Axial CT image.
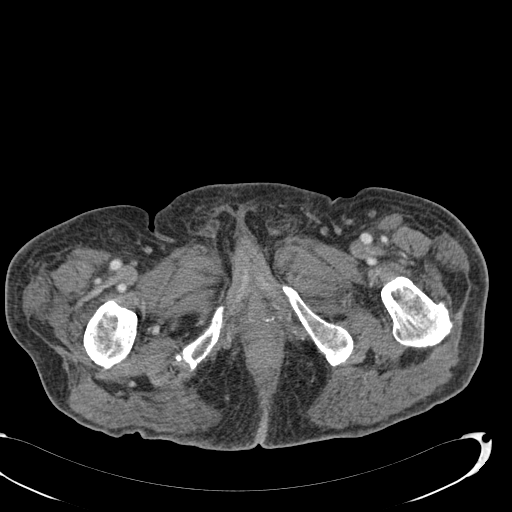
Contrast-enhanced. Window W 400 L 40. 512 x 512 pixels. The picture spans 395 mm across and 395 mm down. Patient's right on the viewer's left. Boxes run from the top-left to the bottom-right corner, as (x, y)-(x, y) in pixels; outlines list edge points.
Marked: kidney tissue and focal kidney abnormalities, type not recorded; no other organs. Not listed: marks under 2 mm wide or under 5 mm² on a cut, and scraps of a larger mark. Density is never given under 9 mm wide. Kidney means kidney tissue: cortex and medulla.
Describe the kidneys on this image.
No kidney is on this slice, which lies about 18 cm below the level of the kidneys.